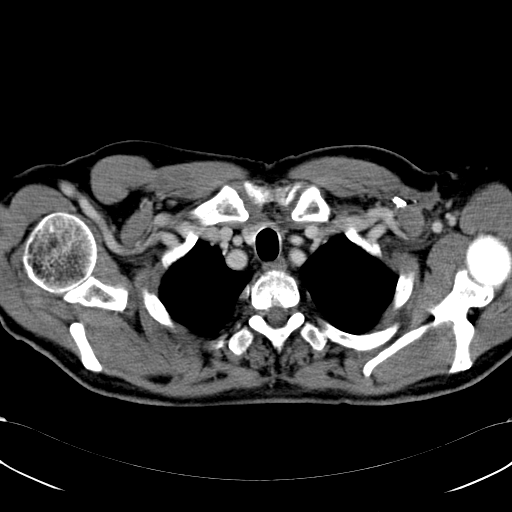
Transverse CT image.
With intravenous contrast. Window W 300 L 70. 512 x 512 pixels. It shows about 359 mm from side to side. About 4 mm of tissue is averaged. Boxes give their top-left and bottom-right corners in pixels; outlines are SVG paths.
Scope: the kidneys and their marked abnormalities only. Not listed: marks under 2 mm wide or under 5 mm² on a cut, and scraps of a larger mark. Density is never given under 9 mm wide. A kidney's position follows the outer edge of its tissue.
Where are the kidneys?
The slice lies above the level of the kidneys, by roughly 26 cm; no kidney tissue is cut.
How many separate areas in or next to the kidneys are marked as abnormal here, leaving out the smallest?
None.